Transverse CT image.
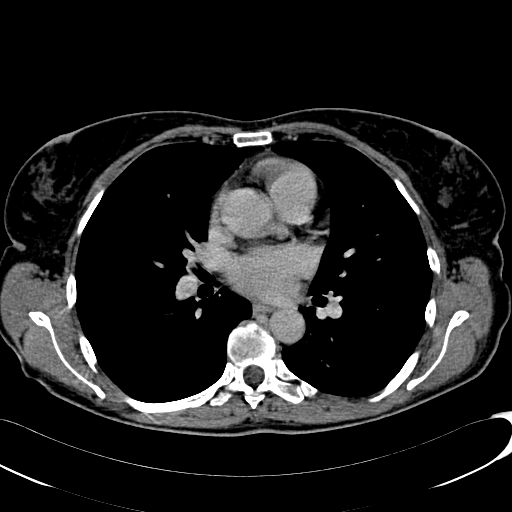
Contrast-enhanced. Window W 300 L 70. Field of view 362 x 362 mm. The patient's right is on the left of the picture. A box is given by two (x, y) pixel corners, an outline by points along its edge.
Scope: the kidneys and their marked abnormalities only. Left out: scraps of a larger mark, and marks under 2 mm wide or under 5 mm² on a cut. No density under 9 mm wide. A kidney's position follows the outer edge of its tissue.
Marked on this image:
This slice is roughly 10 cm above the level of the kidneys and shows no kidney.